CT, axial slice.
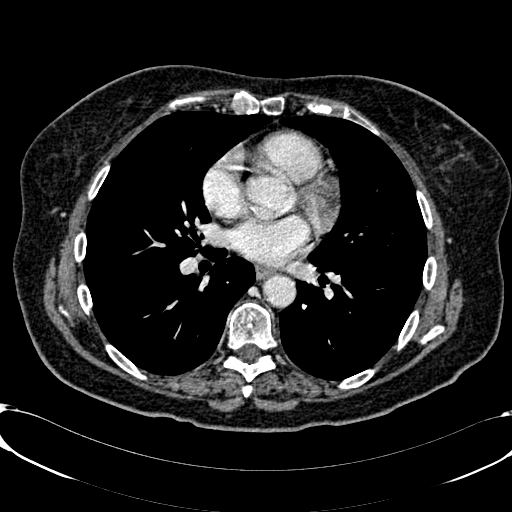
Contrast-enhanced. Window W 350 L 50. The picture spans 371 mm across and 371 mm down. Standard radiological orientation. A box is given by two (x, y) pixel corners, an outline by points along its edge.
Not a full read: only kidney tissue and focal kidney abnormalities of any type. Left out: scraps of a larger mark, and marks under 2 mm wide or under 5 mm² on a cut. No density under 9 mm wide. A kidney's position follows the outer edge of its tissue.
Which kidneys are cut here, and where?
No kidney is on this slice, which lies about 9 cm above the level of the kidneys.
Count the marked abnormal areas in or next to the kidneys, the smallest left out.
None.